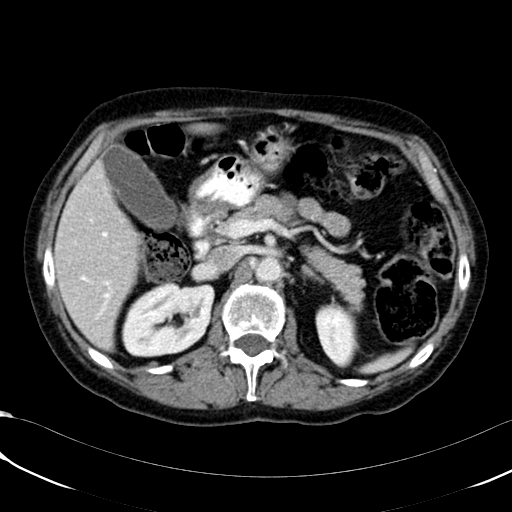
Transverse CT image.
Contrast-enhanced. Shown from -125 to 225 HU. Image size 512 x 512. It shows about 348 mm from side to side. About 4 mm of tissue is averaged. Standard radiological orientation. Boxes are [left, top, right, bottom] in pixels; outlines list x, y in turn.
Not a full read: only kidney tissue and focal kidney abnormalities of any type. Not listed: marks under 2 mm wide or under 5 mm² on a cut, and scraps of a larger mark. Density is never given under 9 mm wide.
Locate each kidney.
The right renal parenchyma is at [120, 282, 217, 359]. Left kidney [314, 305, 357, 368], at the level of its upper pole.
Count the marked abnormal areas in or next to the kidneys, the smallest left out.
None.
No lesion is recorded in either kidney on this cut.